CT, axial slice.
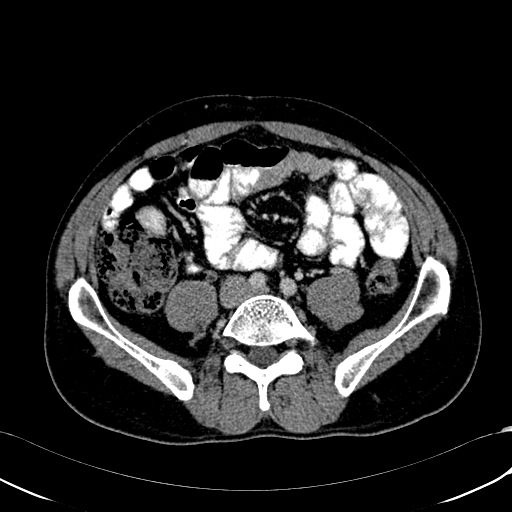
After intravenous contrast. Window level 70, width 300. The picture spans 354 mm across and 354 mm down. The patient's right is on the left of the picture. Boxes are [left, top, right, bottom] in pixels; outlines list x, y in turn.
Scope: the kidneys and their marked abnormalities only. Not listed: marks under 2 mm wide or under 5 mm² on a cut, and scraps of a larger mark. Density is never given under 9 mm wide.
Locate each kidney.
The slice lies below the level of the kidneys, by about 4 cm; no kidney tissue is cut.
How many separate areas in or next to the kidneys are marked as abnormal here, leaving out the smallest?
None.